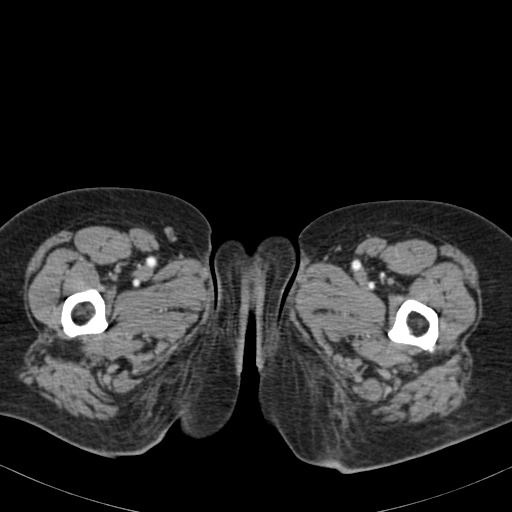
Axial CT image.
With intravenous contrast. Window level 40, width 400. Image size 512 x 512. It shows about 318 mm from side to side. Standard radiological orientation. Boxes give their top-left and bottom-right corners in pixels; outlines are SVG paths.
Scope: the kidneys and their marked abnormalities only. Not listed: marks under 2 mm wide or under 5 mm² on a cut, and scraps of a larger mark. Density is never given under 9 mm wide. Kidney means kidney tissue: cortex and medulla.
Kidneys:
The slice lies below the level of the kidneys, by about 26 cm; no kidney tissue is cut.